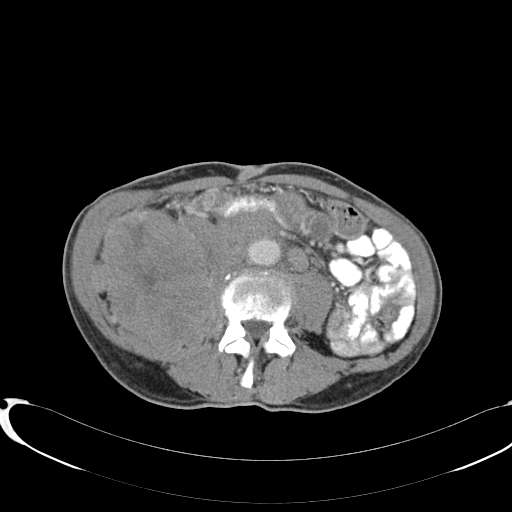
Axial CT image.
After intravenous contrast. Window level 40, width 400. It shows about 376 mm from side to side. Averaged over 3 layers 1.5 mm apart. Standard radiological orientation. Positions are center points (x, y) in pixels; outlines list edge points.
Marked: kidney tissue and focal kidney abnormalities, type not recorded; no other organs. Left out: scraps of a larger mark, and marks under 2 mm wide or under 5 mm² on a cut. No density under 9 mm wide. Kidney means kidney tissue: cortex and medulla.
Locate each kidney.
No kidney is on this slice, which lies less than 3 cm below the level of the kidneys.
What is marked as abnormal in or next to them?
None.